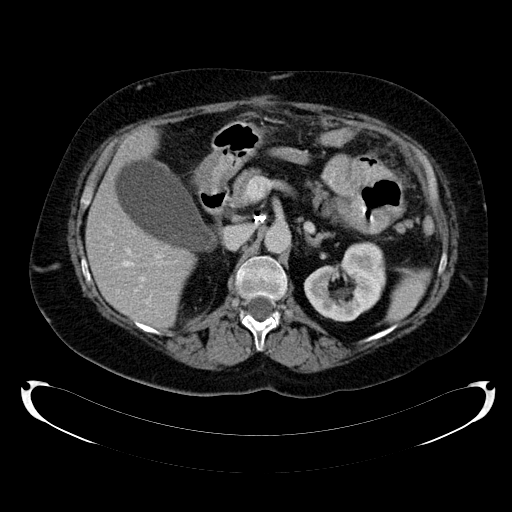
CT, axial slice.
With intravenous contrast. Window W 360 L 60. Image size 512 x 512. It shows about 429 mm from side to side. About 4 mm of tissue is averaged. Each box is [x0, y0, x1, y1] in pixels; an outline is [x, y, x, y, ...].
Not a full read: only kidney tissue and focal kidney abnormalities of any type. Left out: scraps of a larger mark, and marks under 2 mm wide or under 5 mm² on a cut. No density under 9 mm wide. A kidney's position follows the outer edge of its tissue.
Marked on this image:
The right kidney is absent. Left kidney tissue: outline [358, 243, 372, 243, 373, 245, 381, 249, 383, 255, 383, 268, 385, 280, 380, 298, 374, 306, 364, 311, 356, 319, 352, 321, 337, 321, 329, 319, 328, 317, 321, 315, 310, 303, 306, 295, 306, 292, 304, 291, 304, 282, 311, 273, 317, 269, 320, 269, 323, 266, 338, 267, 339, 277, 335, 279, 333, 282, 329, 283, 328, 289, 331, 292, 332, 296, 338, 303, 340, 301, 350, 301, 352, 299, 353, 290, 356, 287, 356, 285, 348, 277, 348, 275, 341, 269, 341, 263, 343, 262, 344, 255, 347, 249, 353, 245, 357, 245].